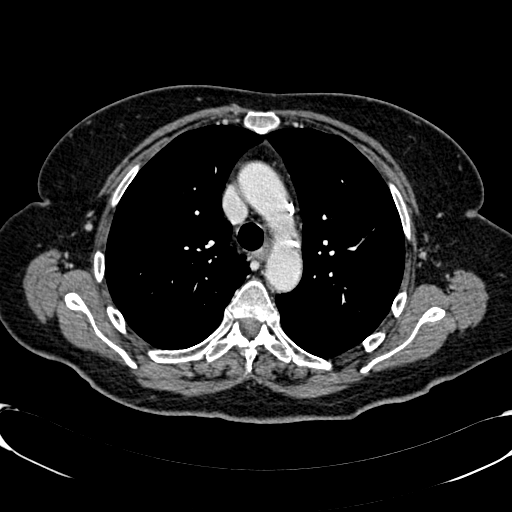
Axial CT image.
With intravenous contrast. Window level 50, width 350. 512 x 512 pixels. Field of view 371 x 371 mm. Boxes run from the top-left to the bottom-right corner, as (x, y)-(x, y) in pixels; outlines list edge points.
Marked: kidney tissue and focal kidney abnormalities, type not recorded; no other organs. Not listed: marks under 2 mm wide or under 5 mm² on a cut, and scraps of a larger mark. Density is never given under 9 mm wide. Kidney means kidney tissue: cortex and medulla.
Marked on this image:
No kidney is on this slice, which lies about 16 cm above the level of the kidneys.